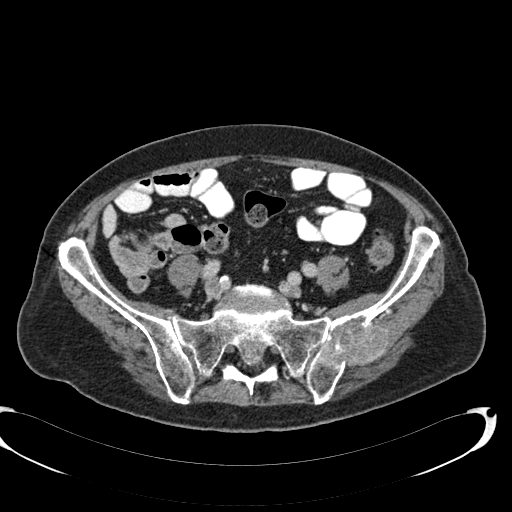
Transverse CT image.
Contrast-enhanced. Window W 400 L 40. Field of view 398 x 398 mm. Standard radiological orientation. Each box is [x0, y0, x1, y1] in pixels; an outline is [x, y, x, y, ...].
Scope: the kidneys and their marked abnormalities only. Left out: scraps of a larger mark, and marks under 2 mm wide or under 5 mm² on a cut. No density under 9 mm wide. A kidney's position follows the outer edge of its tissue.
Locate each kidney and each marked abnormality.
This slice is about 9 cm below the level of the kidneys and shows no kidney.